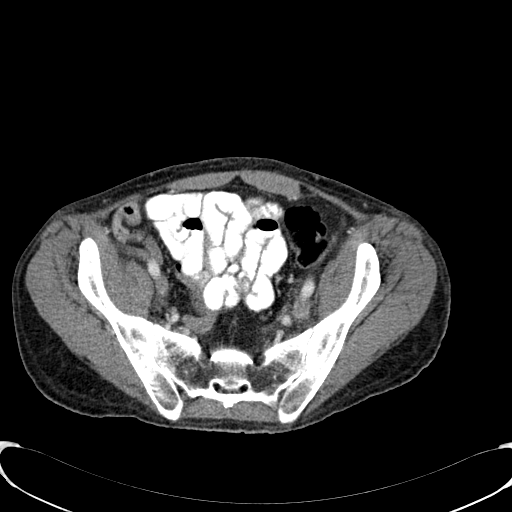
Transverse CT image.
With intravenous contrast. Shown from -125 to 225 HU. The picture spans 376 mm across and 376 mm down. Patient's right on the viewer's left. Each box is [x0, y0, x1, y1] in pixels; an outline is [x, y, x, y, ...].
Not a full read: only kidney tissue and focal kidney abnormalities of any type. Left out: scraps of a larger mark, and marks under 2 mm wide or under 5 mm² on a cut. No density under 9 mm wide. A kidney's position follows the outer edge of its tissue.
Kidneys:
No kidney is on this slice, which lies about 10 cm below the level of the kidneys.